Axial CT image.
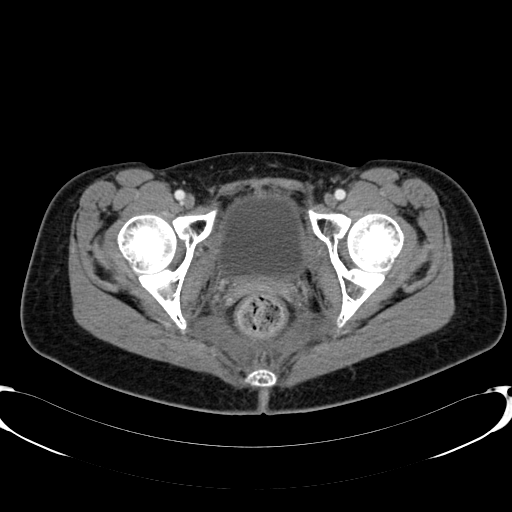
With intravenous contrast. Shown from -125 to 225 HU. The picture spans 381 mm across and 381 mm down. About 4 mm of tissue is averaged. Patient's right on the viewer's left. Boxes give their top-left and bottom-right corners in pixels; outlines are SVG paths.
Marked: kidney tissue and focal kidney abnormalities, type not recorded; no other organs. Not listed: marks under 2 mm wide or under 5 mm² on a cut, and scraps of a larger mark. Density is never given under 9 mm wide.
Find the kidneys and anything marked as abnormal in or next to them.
This slice is about 15 cm below the level of the kidneys and shows no kidney.